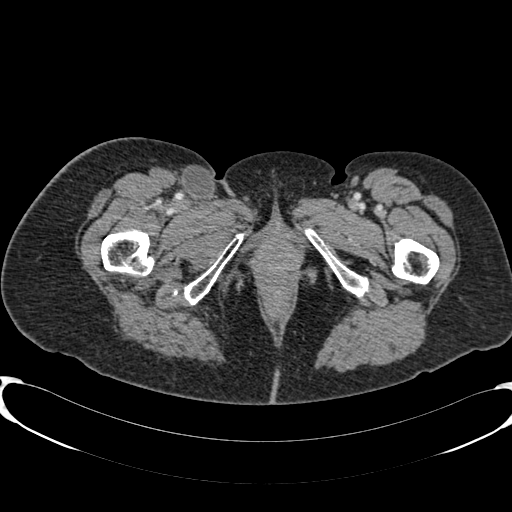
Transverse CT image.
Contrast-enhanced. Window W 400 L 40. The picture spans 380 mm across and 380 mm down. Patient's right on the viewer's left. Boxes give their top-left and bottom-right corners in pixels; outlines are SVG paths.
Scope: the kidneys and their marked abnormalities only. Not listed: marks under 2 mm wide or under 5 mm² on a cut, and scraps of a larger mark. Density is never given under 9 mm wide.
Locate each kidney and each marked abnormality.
This slice is about 21 cm below the level of the kidneys and shows no kidney.